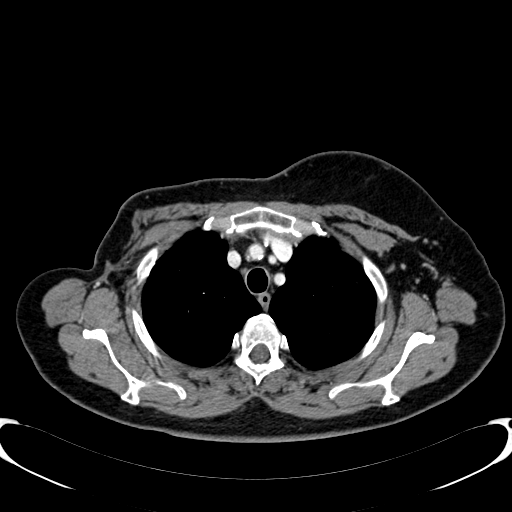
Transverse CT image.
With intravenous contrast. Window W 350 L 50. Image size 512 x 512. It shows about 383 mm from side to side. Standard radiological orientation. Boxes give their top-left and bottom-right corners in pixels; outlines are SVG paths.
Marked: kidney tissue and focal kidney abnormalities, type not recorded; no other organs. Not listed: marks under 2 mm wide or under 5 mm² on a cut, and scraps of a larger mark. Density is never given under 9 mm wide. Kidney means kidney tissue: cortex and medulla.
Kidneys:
No kidney is on this slice, which lies about 23 cm above the level of the kidneys.